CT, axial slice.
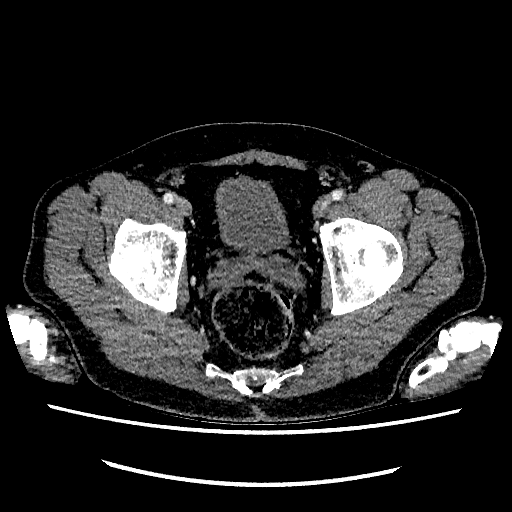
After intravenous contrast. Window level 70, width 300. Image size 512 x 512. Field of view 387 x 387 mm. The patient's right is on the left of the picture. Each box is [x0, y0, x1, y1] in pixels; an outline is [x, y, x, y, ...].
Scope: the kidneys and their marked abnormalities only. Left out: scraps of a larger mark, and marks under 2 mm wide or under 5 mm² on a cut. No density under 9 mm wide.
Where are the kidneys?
This slice is roughly 16 cm below the level of the kidney and shows no kidney.
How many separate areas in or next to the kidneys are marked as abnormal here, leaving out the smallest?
None.